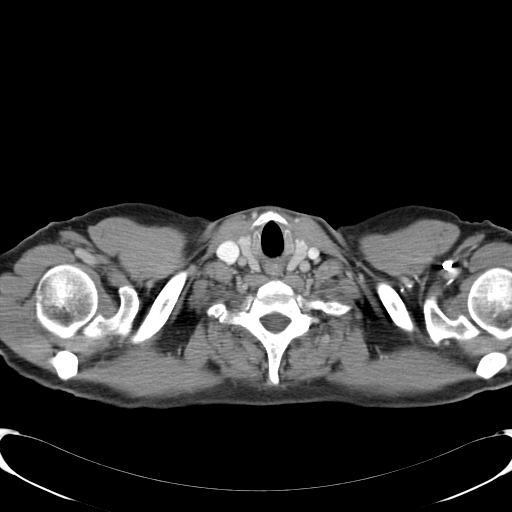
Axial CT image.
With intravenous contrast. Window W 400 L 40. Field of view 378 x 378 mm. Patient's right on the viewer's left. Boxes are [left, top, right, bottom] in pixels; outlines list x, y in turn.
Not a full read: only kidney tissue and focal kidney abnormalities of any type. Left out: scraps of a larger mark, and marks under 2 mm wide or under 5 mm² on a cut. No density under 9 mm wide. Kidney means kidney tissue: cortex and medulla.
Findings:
This slice is roughly 30 cm above the level of the kidney and shows no kidney.